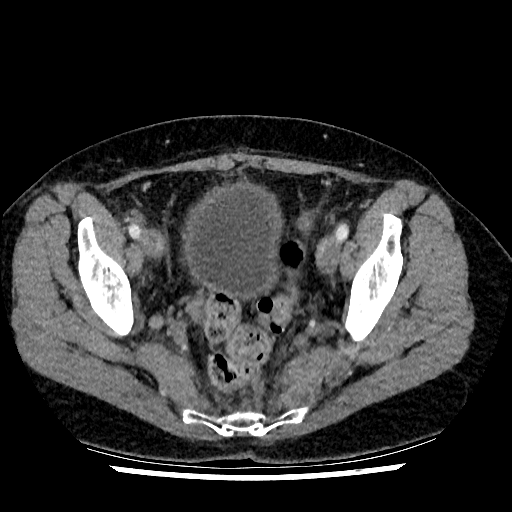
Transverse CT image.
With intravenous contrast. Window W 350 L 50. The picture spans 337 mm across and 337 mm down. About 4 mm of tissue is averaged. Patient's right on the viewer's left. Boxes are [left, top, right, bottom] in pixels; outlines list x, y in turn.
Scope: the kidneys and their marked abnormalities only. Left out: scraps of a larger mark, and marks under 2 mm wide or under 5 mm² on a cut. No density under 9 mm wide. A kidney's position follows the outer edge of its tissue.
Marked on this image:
No kidney is on this slice, which lies about 13 cm below the level of the kidneys.